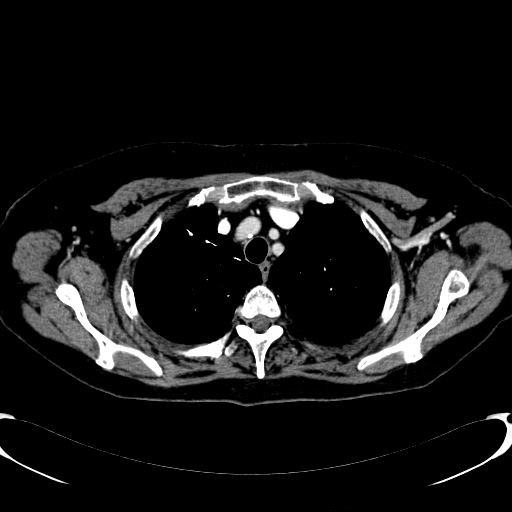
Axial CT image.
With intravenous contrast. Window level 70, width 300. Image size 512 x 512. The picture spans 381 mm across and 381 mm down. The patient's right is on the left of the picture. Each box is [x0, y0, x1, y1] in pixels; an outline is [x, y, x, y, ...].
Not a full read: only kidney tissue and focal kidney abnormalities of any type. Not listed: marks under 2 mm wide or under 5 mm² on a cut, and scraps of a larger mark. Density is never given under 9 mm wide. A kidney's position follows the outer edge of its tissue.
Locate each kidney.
The slice lies above the level of the kidney, by roughly 22 cm; no kidney tissue is cut.
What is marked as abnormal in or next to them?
None.